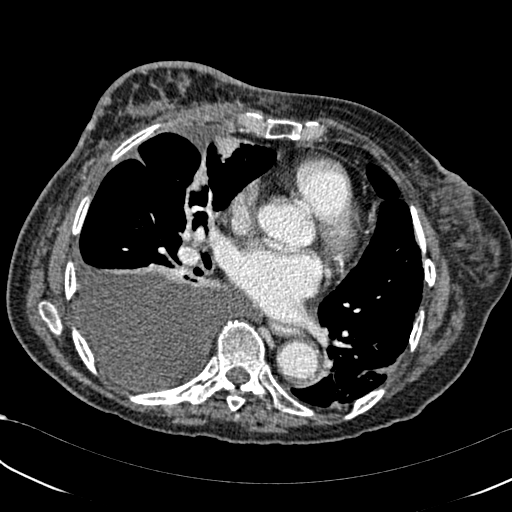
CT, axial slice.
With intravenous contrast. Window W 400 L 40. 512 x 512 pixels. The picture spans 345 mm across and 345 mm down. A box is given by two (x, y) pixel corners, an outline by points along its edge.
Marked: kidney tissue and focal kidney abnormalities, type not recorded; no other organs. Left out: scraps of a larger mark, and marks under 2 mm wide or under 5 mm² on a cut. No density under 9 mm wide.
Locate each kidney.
This slice is about 9 cm above the level of the kidney and shows no kidney.
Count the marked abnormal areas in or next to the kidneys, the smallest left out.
None.